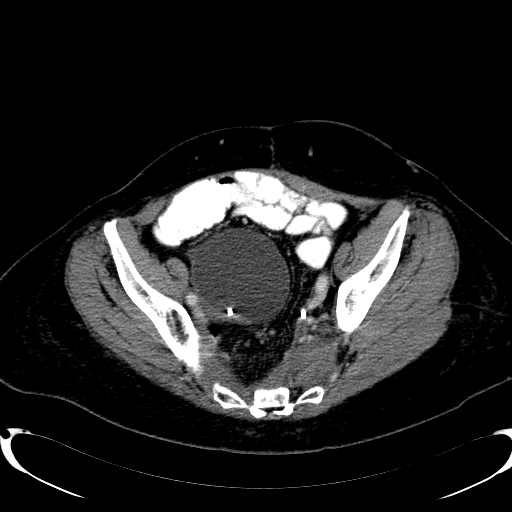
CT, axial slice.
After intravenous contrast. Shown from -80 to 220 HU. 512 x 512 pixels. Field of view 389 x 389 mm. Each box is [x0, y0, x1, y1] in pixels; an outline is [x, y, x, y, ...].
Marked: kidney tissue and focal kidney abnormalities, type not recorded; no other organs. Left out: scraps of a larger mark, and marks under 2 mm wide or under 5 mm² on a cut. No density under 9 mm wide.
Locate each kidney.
No kidney is on this slice, which lies about 12 cm below the level of the kidneys.
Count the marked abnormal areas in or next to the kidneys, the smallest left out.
None.